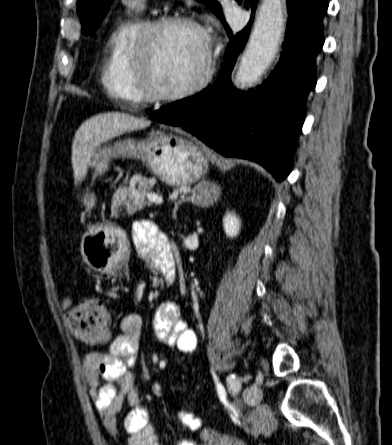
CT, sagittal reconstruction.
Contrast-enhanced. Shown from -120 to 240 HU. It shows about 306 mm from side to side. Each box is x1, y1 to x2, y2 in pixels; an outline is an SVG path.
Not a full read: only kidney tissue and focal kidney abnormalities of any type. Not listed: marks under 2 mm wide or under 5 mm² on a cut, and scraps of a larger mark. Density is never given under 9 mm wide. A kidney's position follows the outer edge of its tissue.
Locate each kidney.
The left renal parenchyma is at x1=221 y1=211 x2=242 y2=238.
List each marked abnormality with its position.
No focal abnormality is marked in the left kidney on this image.